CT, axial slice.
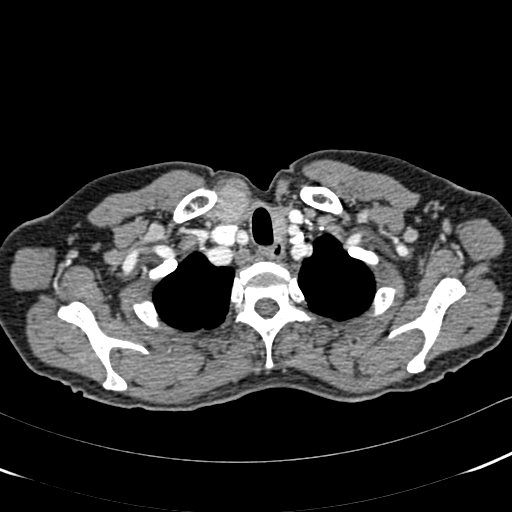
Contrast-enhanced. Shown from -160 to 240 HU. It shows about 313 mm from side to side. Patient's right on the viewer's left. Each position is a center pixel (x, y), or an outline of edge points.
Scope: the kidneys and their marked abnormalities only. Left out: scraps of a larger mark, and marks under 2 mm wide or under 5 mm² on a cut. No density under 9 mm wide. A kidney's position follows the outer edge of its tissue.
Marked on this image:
This slice is about 21 cm above the level of the kidneys and shows no kidney.